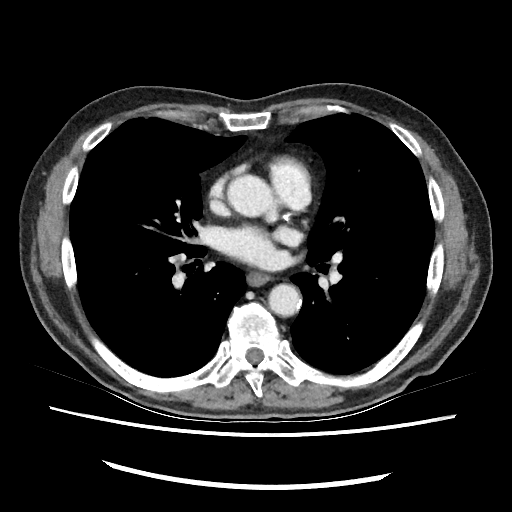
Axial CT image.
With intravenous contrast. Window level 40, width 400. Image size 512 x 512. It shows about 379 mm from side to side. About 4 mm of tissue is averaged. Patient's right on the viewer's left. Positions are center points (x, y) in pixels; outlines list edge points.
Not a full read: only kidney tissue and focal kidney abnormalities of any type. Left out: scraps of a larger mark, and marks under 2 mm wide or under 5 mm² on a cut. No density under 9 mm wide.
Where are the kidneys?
This slice is about 13 cm above the level of the kidneys and shows no kidney.
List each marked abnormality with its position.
None.